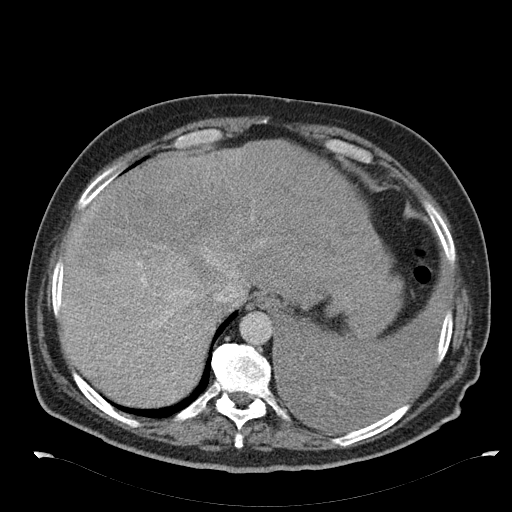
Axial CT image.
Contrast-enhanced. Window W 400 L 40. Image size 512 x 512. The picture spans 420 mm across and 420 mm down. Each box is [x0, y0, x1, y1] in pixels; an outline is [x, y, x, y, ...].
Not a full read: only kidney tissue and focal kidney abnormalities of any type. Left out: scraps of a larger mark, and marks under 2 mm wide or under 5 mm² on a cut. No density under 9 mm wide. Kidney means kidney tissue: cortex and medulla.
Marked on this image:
No kidney is on this slice, which lies about 6 cm above the level of the kidneys.